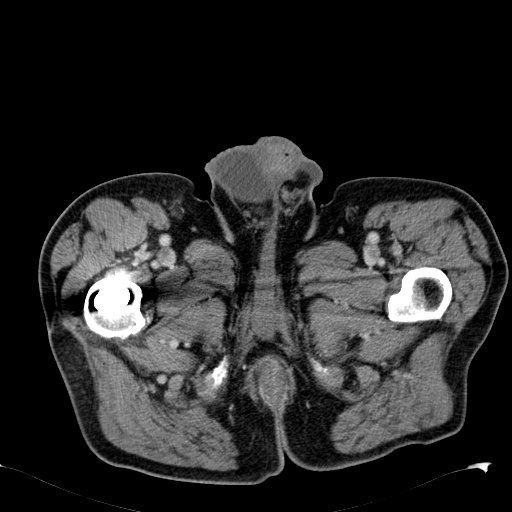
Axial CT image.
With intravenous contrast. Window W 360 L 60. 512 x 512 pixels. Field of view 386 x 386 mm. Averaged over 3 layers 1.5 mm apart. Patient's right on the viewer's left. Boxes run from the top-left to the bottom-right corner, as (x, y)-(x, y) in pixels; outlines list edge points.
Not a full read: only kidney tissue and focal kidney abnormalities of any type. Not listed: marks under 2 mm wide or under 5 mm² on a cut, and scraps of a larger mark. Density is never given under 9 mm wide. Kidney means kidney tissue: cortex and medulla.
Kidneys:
The slice lies below the level of the kidney, by roughly 21 cm; no kidney tissue is cut.